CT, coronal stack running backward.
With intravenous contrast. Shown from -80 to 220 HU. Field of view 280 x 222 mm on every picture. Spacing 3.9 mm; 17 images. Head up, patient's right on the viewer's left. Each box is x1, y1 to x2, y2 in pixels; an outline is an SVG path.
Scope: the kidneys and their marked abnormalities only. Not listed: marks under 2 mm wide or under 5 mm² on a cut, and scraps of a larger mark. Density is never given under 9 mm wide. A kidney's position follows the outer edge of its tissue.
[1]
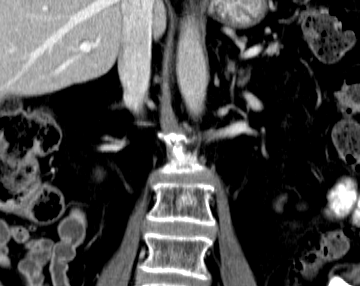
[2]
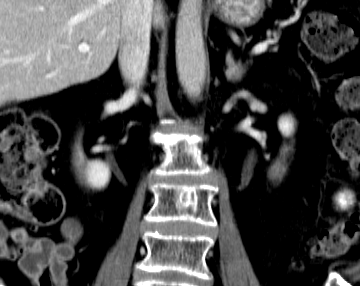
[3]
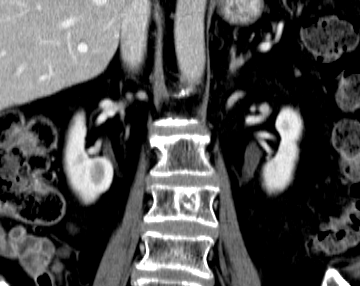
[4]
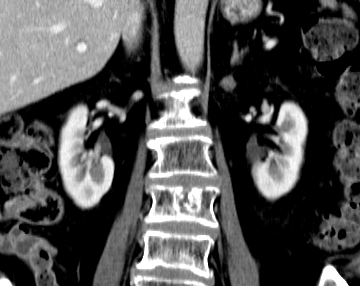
Left kidney: first seen on image 2. The right kidney comes into view on image 2. On image 3, right kidney x1=62 y1=112 x2=115 y2=204 and left kidney x1=261 y1=105 x2=305 y2=194. Images 1 to 4: no lesion recorded.
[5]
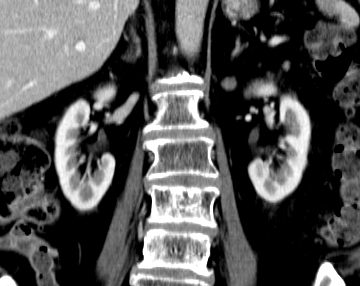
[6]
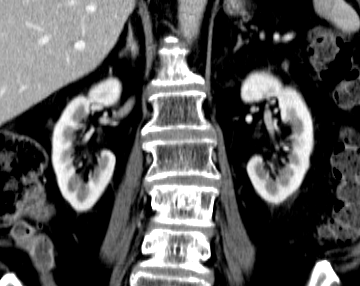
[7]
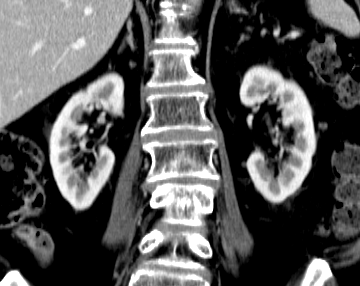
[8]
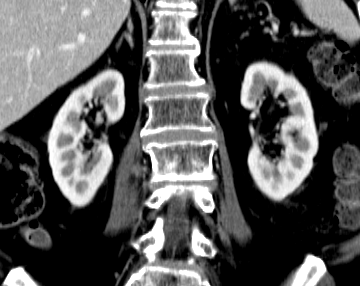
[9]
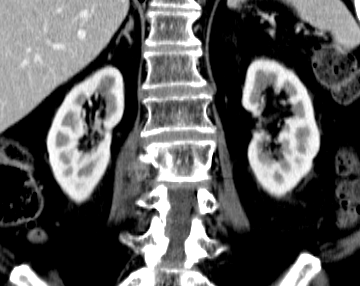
Image 9: right kidney x1=45 y1=64 x2=126 y2=205 and left kidney x1=240 y1=56 x2=322 y2=199.
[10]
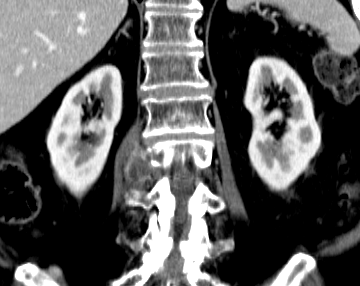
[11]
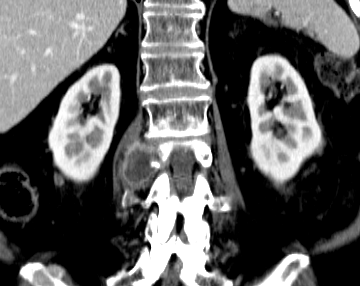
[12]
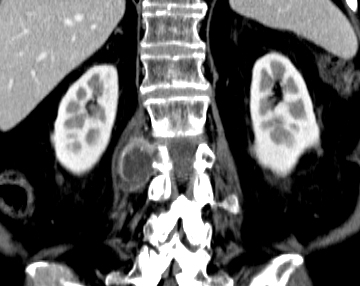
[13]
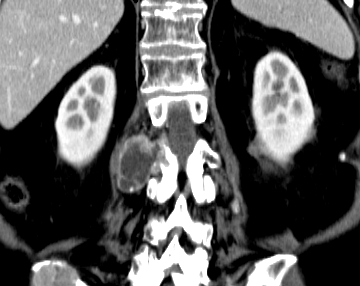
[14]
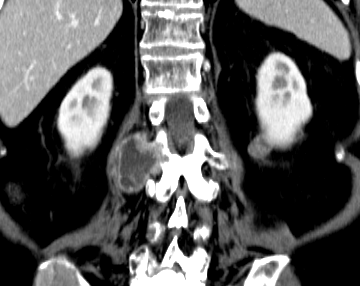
Image 10: right kidney x1=44 y1=63 x2=124 y2=197 and left kidney x1=242 y1=54 x2=323 y2=191. 8 by 8 mm lesion of the right kidney, posterolateral lower third, on images 10 to 12, widest on image 11 at x1=53 y1=175 x2=65 y2=186. 11 by 8 mm lesion of the left kidney, lateral part, at the junction of the lower third and middle third, on images 10 to 12, widest on image 11 at x1=312 y1=142 x2=325 y2=156. A further lesion on the left goes on past image 14.
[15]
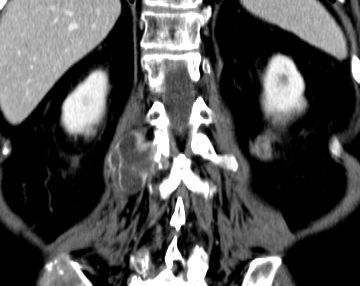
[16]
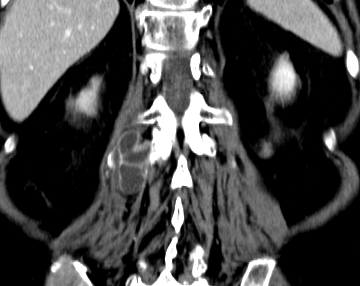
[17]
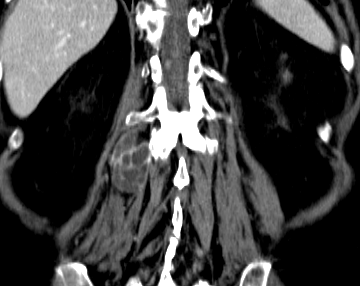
Image 15: right kidney x1=60 y1=68 x2=110 y2=138 and left kidney x1=260 y1=52 x2=308 y2=124. Lesion of the left kidney, posteromedial middle third, 24 by 18 mm, seen from image 11 to 16; on image 14 it is at x1=247 y1=134 x2=272 y2=165; about 55 HU inside, hypodense to the adjacent parenchyma (145 HU). The left kidney ends on image 16. The right kidney ends on image 16.
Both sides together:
The right kidney measures about 12 cm from pole to pole (tissue volume about 130 mL), with one marked lesion.
The left kidney measures about 12 cm from pole to pole (tissue volume about 140 mL), with two marked lesions.